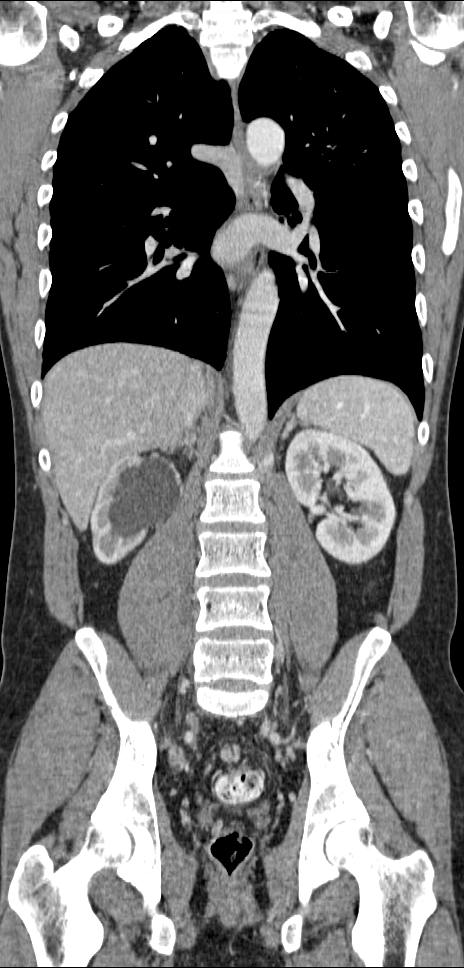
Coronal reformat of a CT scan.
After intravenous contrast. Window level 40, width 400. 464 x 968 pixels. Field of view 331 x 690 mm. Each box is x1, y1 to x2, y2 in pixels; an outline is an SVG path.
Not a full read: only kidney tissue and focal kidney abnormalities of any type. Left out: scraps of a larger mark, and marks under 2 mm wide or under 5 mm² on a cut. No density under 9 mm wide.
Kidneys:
The right renal parenchyma is at x1=89 y1=454 x2=149 y2=568. Left kidney tissue: x1=283 y1=427 x2=398 y2=566.
No focal abnormality is marked in either kidney on this image.